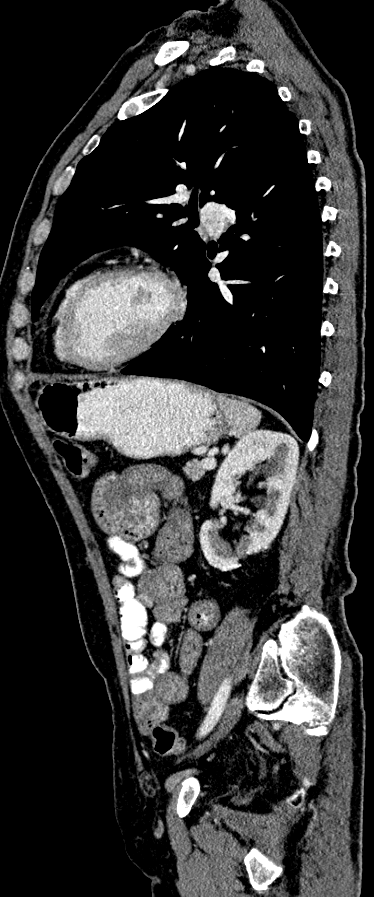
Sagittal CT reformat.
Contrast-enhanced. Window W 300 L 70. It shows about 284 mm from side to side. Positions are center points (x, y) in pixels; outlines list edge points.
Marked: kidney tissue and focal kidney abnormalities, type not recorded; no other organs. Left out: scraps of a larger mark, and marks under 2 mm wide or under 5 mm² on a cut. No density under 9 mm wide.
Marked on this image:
Left kidney tissue: outline (257, 430) (275, 431) (277, 433) (289, 434) (294, 437) (298, 443) (299, 449) (297, 479) (293, 487) (284, 522) (274, 540) (266, 549) (260, 553) (246, 556) (239, 561) (239, 564) (235, 568) (230, 571) (222, 571) (210, 565) (206, 559) (202, 551) (201, 540) (199, 535) (201, 533) (202, 525) (207, 520) (216, 520) (219, 522) (219, 533) (222, 539) (232, 549) (235, 549) (236, 545) (241, 538) (248, 533) (247, 528) (251, 524) (253, 517) (259, 508) (259, 505) (262, 504) (268, 496) (266, 494) (266, 478) (269, 474) (270, 465) (267, 461) (259, 463) (240, 476) (237, 479) (239, 482) (239, 488) (236, 494) (223, 497) (221, 499) (223, 502) (218, 508) (210, 508) (210, 496) (216, 474) (222, 465) (224, 459) (230, 454) (232, 449) (235, 447) (236, 443) (239, 441) (241, 437).